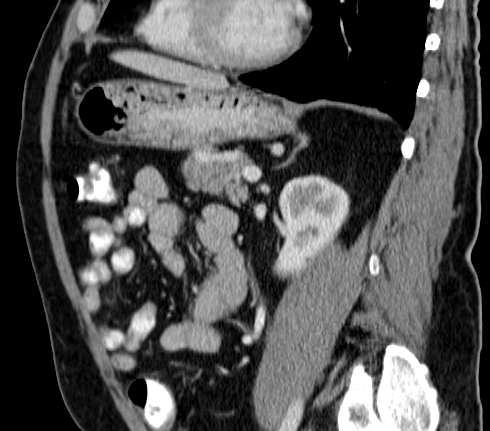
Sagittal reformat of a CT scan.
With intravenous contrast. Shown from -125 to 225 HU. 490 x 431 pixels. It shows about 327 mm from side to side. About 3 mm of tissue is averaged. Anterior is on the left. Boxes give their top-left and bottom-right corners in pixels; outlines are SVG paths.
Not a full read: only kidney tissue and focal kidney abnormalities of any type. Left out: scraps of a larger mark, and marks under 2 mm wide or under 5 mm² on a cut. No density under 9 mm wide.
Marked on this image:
Left kidney tissue: x1=271 y1=173 x2=350 y2=280.